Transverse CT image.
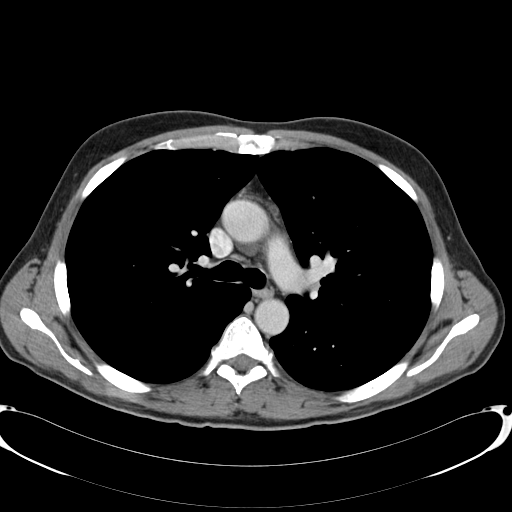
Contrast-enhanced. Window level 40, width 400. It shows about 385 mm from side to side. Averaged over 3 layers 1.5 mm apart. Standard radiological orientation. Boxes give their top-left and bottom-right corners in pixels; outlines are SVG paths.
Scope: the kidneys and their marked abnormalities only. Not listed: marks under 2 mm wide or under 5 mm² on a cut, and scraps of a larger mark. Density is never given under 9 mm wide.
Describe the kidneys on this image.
The slice lies above the level of the kidneys, by about 19 cm; no kidney tissue is cut.